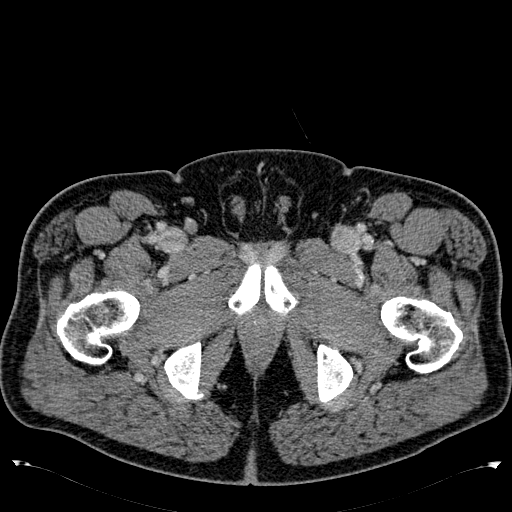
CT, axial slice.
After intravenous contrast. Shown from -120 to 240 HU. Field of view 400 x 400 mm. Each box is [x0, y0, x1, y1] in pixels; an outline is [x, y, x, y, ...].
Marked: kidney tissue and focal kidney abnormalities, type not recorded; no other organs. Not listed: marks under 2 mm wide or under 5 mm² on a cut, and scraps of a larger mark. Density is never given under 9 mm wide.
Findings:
The slice lies below the level of the kidneys, by roughly 21 cm; no kidney tissue is cut.